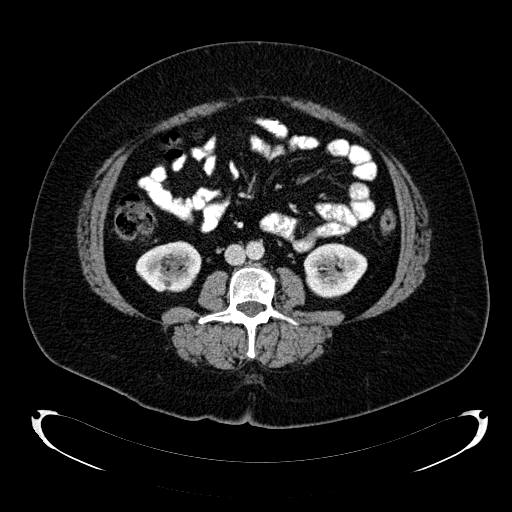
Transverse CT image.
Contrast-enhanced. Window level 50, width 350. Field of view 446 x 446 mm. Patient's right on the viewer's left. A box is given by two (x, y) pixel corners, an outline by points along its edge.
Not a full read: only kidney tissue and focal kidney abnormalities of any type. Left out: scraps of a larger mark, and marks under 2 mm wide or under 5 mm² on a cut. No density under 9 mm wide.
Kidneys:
Right kidney tissue: outline (173, 242) (186, 242) (199, 253) (201, 257) (200, 270) (197, 273) (191, 286) (184, 290) (180, 290) (179, 292) (168, 290) (167, 287) (171, 286) (172, 284) (170, 281) (167, 280) (165, 280) (163, 282) (166, 288) (165, 290) (156, 290) (140, 276) (137, 271) (138, 261) (149, 250) (156, 247) (168, 245) (169, 243); the slice crosses its lower pole. Left kidney tissue: outline (327, 244) (339, 244) (349, 247) (354, 249) (366, 258) (367, 265) (363, 276) (358, 280) (355, 286) (348, 293) (339, 296) (325, 297) (313, 292) (308, 284) (308, 277) (307, 273) (305, 272) (304, 262) (309, 254) (313, 250), at the level of its lower pole.
Lesion of the right kidney, posterior part, 8 x 6 mm, at (162, 279)-(173, 288).
No lesion is recorded in the left kidney on this cut.